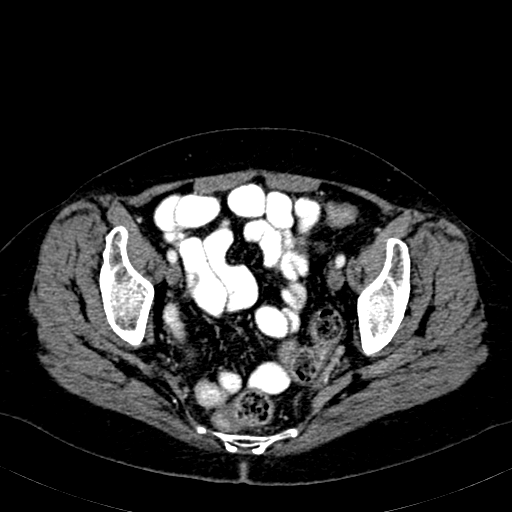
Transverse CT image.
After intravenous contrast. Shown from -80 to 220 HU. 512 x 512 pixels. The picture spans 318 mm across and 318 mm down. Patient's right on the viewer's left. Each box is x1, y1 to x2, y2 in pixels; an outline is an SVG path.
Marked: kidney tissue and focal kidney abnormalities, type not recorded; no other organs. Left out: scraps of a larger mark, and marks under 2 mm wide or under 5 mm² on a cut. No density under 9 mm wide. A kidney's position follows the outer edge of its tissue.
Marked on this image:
No kidney is on this slice, which lies roughly 15 cm below the level of the kidneys.